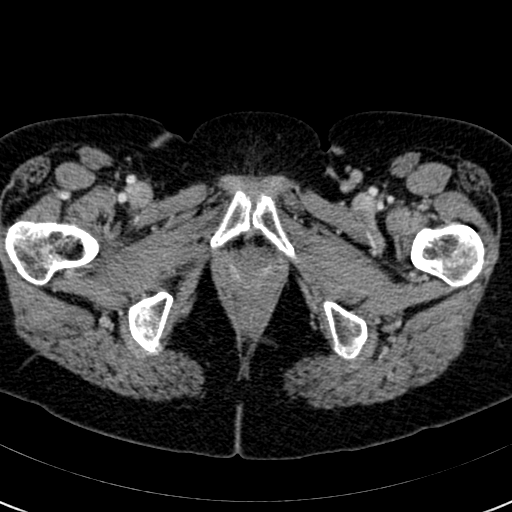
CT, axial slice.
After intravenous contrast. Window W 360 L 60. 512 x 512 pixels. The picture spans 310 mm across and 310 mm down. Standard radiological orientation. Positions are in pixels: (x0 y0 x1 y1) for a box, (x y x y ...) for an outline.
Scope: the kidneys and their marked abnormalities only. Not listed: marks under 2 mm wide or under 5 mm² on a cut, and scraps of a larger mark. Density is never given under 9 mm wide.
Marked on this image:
No kidney is on this slice, which lies roughly 24 cm below the level of the kidneys.